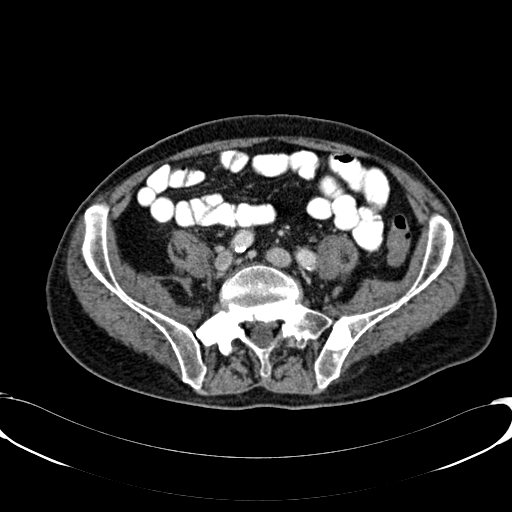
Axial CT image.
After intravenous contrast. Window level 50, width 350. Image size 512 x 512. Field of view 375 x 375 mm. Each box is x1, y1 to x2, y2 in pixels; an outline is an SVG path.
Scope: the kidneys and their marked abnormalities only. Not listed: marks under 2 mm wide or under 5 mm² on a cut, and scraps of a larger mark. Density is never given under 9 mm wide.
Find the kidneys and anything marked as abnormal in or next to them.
This slice is about 7 cm below the level of the kidneys and shows no kidney.